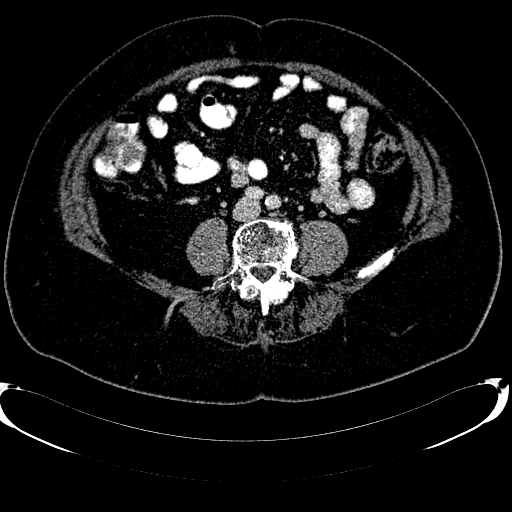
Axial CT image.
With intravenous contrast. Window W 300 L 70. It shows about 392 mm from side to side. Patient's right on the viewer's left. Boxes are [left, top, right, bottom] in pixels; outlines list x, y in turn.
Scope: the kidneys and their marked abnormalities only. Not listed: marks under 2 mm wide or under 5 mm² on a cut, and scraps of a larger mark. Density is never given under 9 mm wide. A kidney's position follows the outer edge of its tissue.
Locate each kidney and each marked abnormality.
No kidney is on this slice, which lies less than 3 cm below the level of the kidneys.